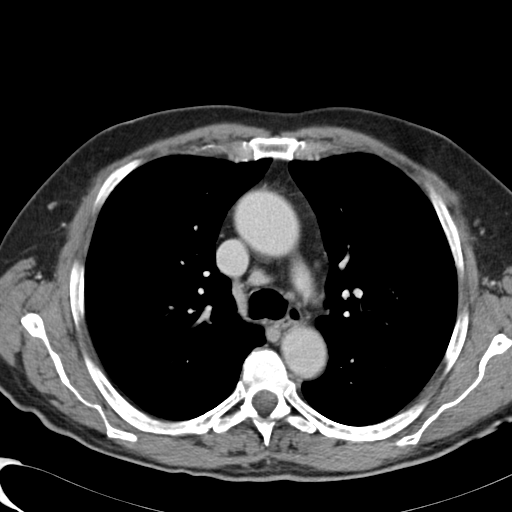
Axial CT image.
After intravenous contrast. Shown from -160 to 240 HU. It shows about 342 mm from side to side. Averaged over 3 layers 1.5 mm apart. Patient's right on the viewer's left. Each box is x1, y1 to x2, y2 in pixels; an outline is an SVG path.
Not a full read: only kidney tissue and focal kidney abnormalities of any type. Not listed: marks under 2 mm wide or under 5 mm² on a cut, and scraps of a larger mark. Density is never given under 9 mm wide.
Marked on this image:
The slice lies above the level of the kidneys, by roughly 18 cm; no kidney tissue is cut.